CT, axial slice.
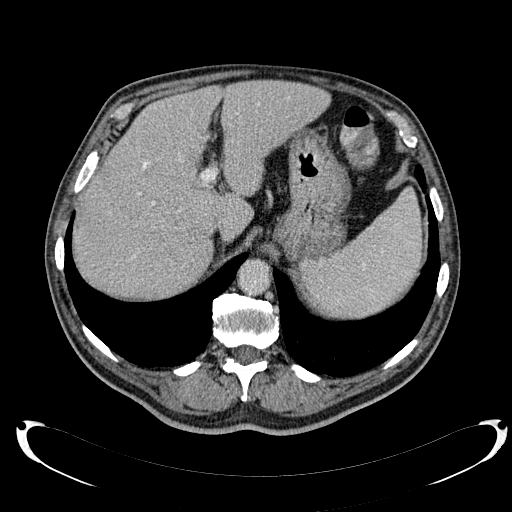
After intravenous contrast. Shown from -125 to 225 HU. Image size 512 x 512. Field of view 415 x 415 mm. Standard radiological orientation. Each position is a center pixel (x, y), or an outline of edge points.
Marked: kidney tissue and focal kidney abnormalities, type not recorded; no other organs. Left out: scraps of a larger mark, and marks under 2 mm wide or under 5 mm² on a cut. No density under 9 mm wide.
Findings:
No kidney is on this slice, which lies roughly 4 cm above the level of the kidneys.